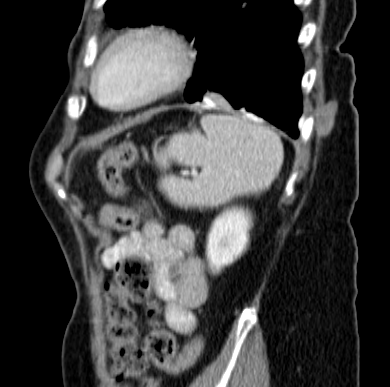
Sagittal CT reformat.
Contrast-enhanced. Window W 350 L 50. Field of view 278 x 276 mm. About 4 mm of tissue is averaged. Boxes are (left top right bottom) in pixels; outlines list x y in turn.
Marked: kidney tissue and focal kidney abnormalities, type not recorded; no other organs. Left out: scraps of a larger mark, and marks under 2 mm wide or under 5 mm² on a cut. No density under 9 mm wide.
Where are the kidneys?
Left kidney (205 206 253 272).
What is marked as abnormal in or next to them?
The left kidney shows no marked abnormality here.